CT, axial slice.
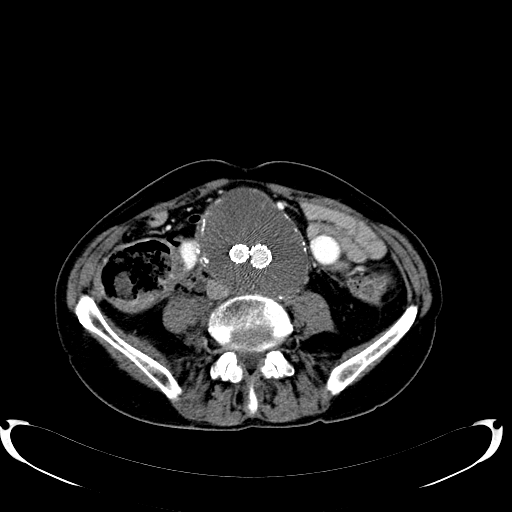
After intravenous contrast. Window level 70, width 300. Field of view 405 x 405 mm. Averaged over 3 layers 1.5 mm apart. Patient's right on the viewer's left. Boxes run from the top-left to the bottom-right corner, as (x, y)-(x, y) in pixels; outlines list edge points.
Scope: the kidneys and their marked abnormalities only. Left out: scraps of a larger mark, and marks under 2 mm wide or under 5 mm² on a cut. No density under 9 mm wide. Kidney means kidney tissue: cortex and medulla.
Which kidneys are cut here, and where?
This slice is less than 3 cm below the level of the kidney and shows no kidney.
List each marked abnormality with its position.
None.